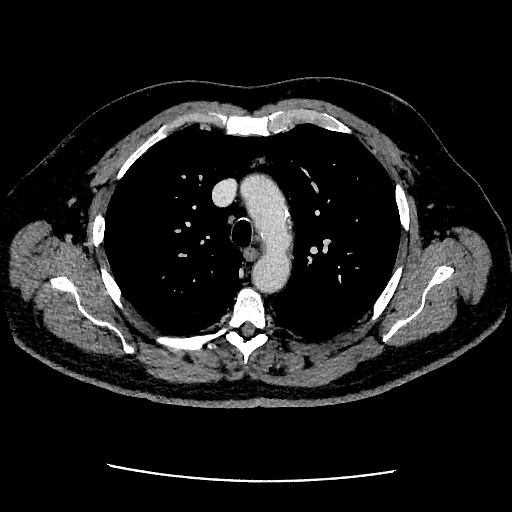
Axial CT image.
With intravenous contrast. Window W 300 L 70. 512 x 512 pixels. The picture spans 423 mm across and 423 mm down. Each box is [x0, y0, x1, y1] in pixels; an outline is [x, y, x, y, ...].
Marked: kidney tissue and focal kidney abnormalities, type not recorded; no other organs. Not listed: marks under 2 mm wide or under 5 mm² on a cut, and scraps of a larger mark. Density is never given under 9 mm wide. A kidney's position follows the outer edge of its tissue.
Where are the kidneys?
This slice is about 19 cm above the level of the kidneys and shows no kidney.
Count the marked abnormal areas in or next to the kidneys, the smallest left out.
None.